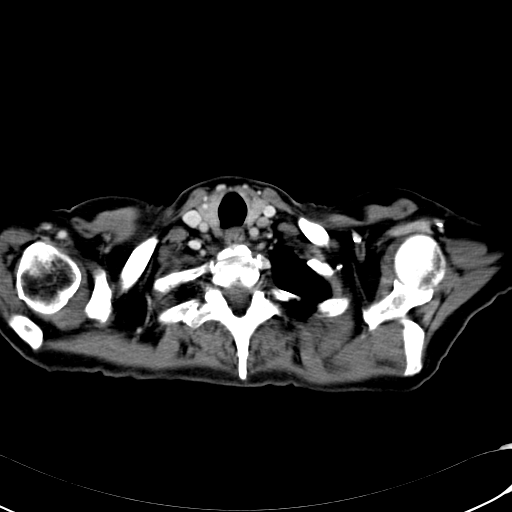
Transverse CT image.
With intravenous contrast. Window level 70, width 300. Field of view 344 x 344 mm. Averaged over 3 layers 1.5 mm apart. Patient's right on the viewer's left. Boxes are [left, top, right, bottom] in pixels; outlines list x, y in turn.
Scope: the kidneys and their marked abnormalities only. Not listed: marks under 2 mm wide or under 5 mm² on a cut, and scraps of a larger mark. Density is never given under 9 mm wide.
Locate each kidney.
This slice is about 23 cm above the level of the kidneys and shows no kidney.
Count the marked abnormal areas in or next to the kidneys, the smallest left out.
None.